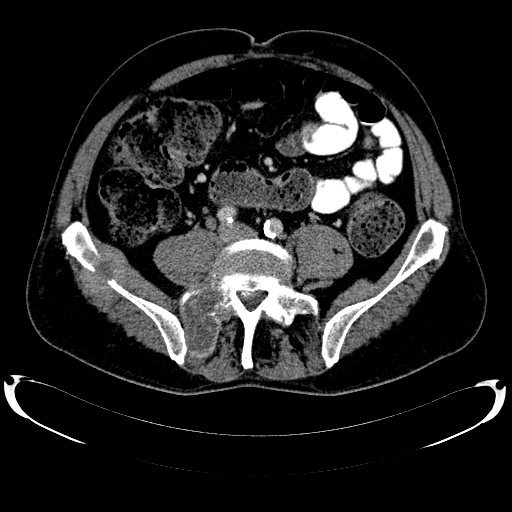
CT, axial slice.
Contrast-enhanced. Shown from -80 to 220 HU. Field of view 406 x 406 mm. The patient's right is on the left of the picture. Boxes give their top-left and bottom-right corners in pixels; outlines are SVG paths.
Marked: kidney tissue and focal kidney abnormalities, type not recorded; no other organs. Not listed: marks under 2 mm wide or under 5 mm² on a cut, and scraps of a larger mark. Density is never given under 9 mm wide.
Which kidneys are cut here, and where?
This slice is about 4 cm below the level of the kidneys and shows no kidney.
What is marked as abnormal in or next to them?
None.